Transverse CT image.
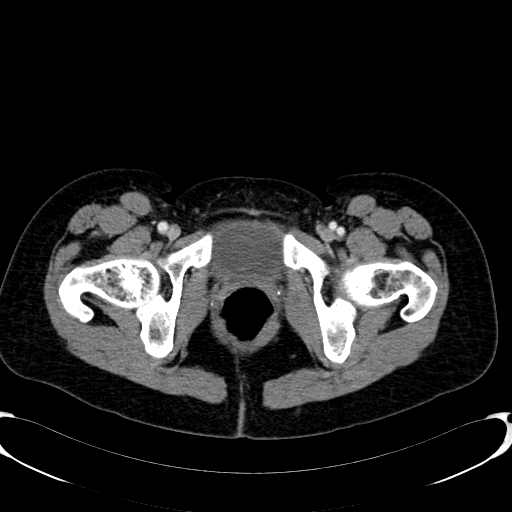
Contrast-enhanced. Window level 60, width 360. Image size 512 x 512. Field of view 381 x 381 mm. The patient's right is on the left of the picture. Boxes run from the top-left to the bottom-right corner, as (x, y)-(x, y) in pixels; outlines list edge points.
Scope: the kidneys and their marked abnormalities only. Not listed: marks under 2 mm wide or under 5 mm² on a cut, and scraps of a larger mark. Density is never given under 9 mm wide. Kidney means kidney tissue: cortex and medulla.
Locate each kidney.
No kidney is on this slice, which lies roughly 20 cm below the level of the kidneys.
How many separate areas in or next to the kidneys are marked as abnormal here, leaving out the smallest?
None.